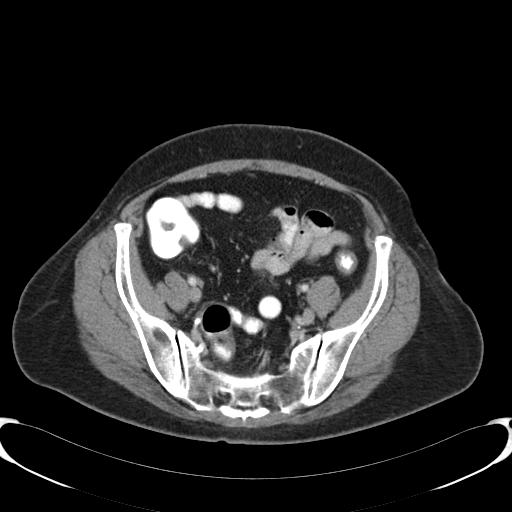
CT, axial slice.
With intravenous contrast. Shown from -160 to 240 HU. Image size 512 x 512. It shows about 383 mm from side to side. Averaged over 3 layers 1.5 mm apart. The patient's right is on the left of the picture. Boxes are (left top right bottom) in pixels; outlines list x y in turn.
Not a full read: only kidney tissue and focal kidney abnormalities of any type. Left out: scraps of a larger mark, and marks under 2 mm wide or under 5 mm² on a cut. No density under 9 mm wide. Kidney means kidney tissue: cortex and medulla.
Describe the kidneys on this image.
The slice lies below the level of the kidneys, by roughly 8 cm; no kidney tissue is cut.